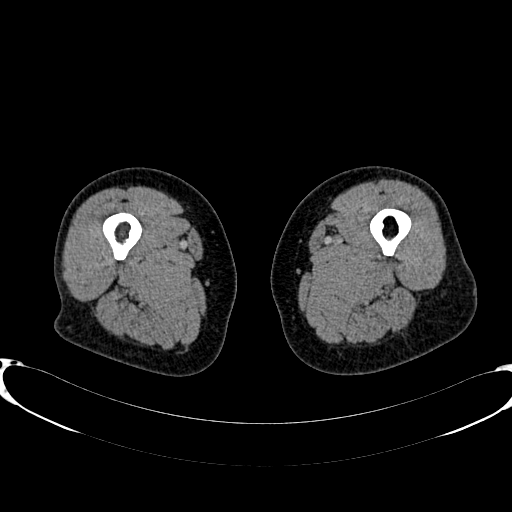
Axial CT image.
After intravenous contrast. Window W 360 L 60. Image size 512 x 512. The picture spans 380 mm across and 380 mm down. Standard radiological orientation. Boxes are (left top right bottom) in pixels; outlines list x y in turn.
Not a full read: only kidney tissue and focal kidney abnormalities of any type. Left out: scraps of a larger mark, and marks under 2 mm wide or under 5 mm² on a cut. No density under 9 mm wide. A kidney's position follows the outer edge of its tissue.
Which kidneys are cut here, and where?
The slice lies below the level of the kidneys, by about 33 cm; no kidney tissue is cut.
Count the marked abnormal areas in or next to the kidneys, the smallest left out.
None.